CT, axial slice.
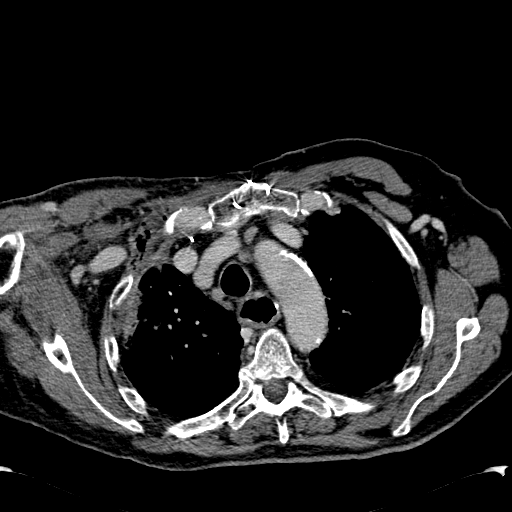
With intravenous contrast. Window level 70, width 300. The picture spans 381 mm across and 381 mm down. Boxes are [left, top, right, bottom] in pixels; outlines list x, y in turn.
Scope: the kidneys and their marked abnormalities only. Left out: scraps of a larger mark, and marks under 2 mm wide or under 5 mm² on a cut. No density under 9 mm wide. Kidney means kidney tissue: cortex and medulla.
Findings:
The slice lies above the level of the kidneys, by roughly 20 cm; no kidney tissue is cut.